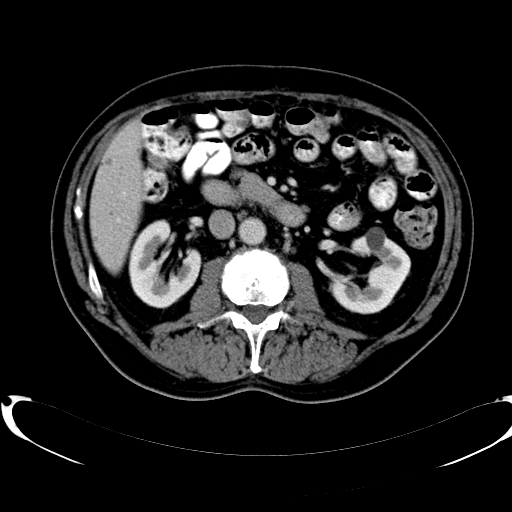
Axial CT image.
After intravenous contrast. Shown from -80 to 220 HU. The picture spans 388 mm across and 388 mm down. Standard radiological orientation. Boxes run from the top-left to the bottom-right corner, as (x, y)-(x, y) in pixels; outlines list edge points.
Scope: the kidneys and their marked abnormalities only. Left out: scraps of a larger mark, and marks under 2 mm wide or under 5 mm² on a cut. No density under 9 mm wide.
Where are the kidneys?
Right kidney (127, 218)-(203, 310), at the level of its mid portion. Left kidney tissue: outline (365, 236) (367, 238) (367, 243) (372, 250) (378, 250) (382, 246) (384, 239) (387, 238) (399, 245) (411, 260) (408, 277) (402, 285) (399, 292) (384, 309) (378, 312) (357, 312) (342, 306) (334, 297) (331, 288) (331, 283) (349, 284) (356, 287) (362, 287) (367, 283) (372, 273) (378, 266) (378, 260) (375, 256) (362, 256) (353, 248) (354, 241), cut through its mid portion.
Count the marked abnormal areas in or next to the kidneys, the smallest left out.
One.
- 18 mm abnormality of the left kidney, anterior part, at (365, 226)-(386, 252); attenuation near 15 HU, near water density.
No abnormality is recorded in the right kidney on this cut.